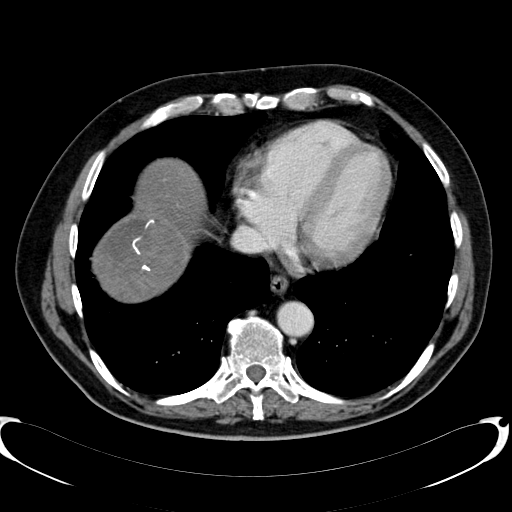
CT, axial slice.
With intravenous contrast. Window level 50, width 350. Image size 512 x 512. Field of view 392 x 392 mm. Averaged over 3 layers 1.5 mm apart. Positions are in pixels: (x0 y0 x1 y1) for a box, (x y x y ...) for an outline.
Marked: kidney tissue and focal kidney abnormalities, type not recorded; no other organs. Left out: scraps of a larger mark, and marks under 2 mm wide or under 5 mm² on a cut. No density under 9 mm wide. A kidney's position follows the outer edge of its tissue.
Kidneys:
The slice lies above the level of the kidneys, by roughly 7 cm; no kidney tissue is cut.